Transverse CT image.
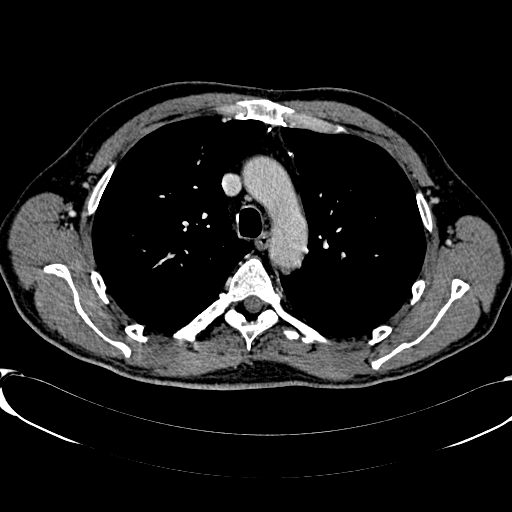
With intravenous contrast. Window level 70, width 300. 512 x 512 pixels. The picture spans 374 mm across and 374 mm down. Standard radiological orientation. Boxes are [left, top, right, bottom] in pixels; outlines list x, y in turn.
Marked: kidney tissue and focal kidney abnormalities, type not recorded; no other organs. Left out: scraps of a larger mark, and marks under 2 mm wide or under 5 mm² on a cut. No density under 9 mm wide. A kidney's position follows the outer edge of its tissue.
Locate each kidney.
The slice lies above the level of the kidneys, by about 18 cm; no kidney tissue is cut.
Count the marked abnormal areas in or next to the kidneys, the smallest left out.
None.